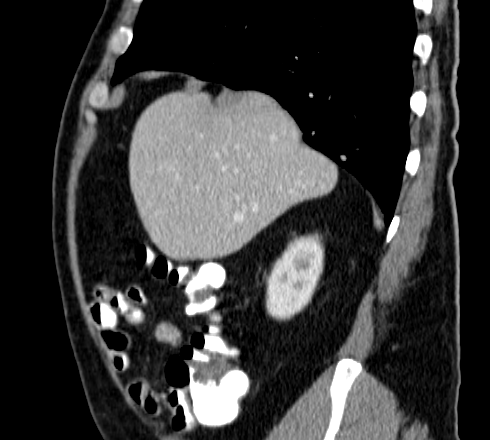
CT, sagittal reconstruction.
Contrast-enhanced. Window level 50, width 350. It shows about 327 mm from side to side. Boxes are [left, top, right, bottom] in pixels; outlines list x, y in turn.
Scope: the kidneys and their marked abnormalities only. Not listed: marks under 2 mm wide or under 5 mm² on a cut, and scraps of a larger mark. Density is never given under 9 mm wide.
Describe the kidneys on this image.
Right kidney tissue: [264, 234, 326, 321].
No focal abnormality is marked in the right kidney on this image.